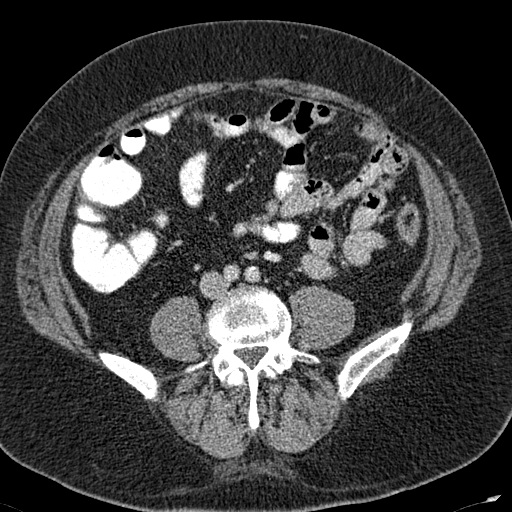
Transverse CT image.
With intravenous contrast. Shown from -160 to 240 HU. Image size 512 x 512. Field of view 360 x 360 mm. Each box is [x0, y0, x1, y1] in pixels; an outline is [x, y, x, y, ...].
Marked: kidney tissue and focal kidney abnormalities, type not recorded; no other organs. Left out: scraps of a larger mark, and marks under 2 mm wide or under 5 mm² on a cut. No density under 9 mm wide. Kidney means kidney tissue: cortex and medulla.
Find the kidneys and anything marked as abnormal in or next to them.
No kidney is on this slice, which lies about 3 cm below the level of the kidneys.